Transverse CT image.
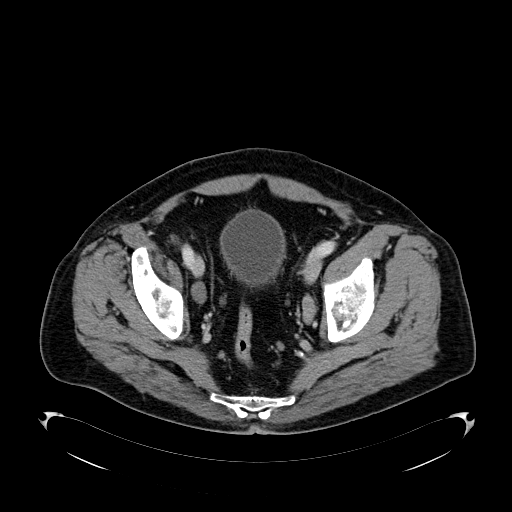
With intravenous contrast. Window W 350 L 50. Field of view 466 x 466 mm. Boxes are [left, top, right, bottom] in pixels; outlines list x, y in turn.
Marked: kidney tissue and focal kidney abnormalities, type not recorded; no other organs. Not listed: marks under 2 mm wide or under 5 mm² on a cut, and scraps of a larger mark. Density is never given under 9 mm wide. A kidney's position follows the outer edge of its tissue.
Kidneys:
This slice is roughly 16 cm below the level of the kidneys and shows no kidney.